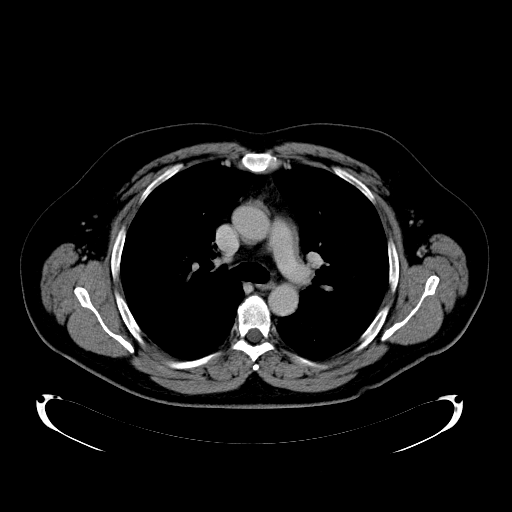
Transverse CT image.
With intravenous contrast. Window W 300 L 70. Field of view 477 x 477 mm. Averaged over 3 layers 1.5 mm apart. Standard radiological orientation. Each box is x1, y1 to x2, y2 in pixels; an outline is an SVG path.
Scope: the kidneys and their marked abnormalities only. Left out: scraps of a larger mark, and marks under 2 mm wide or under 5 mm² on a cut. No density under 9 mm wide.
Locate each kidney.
No kidney is on this slice, which lies about 17 cm above the level of the kidneys.
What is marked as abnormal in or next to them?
None.